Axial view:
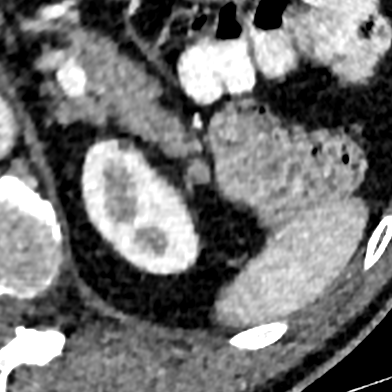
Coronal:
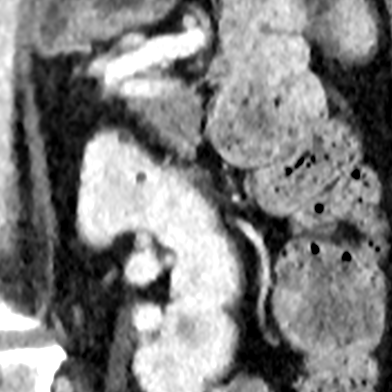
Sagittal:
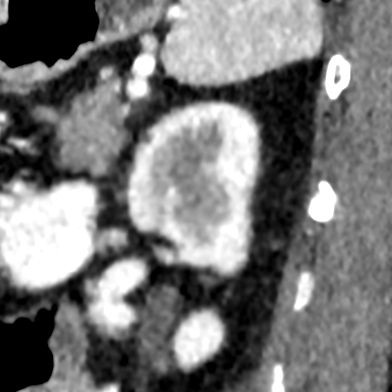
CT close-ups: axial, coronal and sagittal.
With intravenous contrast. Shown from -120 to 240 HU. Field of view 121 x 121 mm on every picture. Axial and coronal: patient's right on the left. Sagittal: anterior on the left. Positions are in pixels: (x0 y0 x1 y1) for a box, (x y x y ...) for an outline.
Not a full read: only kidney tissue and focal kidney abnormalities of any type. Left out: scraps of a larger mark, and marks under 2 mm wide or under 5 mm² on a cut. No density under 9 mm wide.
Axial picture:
The left renal parenchyma is at (81 138 198 278); the slice crosses its upper pole.
- Left renal lesion, at (116 137 134 155); smaller than 5 mm in this plane.
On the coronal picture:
The left renal parenchyma is at (73 127 245 391).
Lesion of the left kidney, at (116 129 134 147); under 5 mm on this cut.
Left renal lesion, at (134 171 147 186); smaller than 5 mm in this plane.
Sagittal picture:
Left kidney tissue: in two parts, outline (205 101 234 103 246 108 259 133 259 165 252 187 252 201 248 209 248 247 245 258 230 273 213 273 185 263 178 255 174 246 164 236 155 231 139 230 131 219 128 209 128 181 130 174 134 167 138 150 150 140 152 129 160 120 176 110 190 104) and outline (202 310 214 313 222 324 222 342 216 351 205 361 192 367 182 366 177 362 176 352 173 346 176 329 188 314).
- Left renal lesion, at (137 129 153 147); smaller than 5 mm in this plane.
The lesion at (116 137 134 155) (axial), (116 129 134 147) (coronal) and (137 129 153 147) (sagittal) is one and the same: left kidney, anterior upper pole.